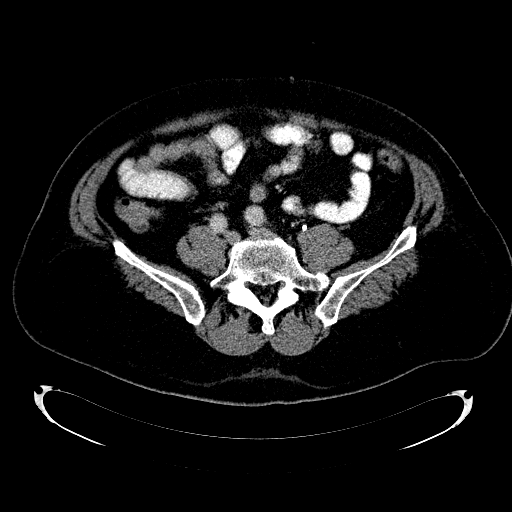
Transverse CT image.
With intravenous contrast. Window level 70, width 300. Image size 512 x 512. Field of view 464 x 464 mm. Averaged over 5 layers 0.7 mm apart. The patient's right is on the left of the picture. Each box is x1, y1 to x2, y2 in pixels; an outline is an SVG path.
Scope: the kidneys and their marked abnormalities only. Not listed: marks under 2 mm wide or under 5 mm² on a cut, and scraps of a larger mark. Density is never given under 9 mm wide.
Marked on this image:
No kidney is on this slice, which lies about 6 cm below the level of the kidneys.